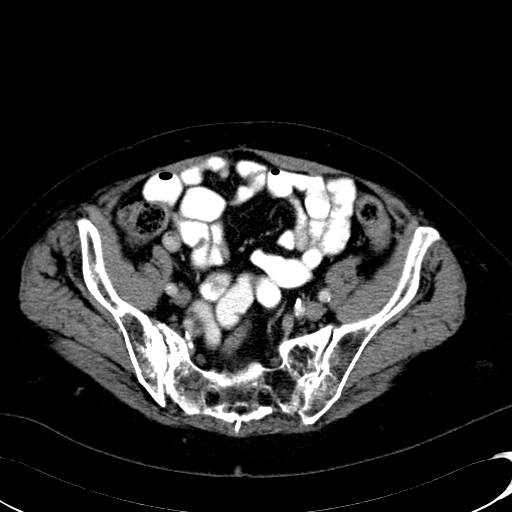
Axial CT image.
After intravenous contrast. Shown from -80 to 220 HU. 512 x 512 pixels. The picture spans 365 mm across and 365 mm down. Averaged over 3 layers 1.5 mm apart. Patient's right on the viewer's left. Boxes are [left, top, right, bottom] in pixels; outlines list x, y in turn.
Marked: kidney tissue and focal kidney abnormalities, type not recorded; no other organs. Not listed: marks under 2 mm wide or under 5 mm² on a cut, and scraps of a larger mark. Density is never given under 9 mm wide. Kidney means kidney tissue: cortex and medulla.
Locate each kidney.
No kidney is on this slice, which lies about 7 cm below the level of the kidneys.
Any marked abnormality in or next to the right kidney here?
No.
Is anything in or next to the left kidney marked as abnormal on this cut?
No.